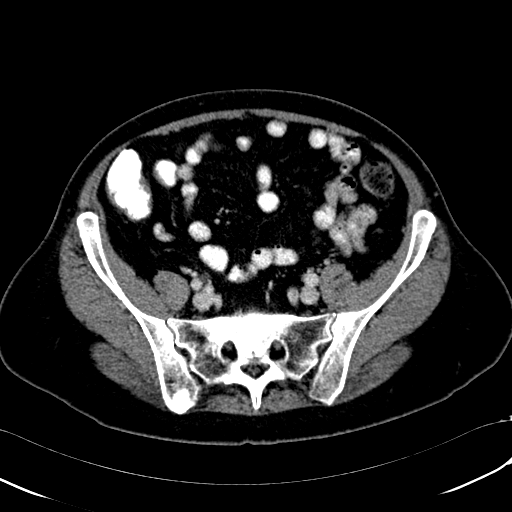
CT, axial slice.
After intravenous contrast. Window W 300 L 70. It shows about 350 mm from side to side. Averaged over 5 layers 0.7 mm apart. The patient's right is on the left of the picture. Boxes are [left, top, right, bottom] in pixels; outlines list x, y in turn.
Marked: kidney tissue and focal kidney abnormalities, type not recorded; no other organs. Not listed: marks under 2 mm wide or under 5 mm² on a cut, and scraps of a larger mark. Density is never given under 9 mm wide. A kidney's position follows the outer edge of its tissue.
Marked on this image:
The slice lies below the level of the kidneys, by roughly 6 cm; no kidney tissue is cut.